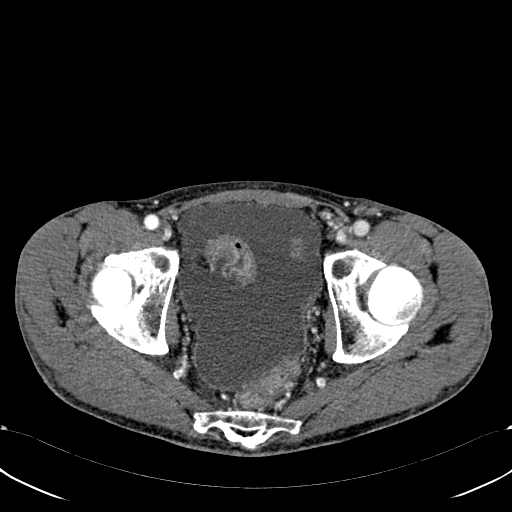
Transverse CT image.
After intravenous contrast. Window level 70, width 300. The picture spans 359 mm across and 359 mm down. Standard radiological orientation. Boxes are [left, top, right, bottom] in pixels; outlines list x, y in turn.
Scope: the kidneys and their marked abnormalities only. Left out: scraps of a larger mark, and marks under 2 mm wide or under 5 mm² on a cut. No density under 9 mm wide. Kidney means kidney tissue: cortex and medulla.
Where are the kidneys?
No kidney is on this slice, which lies about 13 cm below the level of the kidney.
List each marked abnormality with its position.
None.